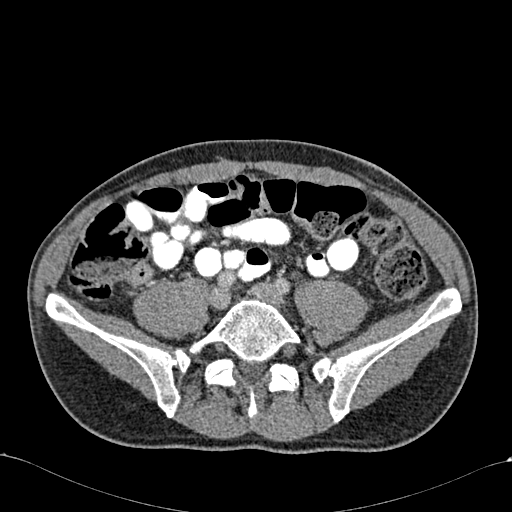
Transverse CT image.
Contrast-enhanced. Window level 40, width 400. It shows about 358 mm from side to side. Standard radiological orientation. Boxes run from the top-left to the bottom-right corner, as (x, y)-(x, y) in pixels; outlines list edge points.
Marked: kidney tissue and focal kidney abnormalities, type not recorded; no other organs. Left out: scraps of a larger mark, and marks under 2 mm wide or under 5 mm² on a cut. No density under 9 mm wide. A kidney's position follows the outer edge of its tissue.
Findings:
The slice lies below the level of the kidney, by roughly 4 cm; no kidney tissue is cut.